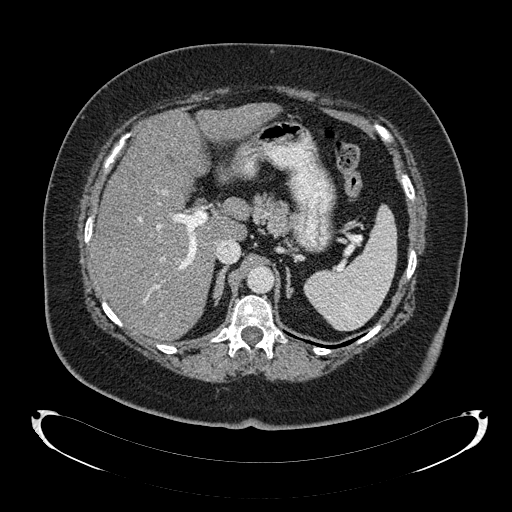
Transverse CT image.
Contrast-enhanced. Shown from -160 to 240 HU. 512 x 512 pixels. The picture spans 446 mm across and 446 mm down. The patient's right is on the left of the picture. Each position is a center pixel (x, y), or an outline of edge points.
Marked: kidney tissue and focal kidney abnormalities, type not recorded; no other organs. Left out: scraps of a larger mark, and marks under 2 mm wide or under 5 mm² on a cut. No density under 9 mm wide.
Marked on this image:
The slice lies above the level of the kidneys, by less than 3 cm; no kidney tissue is cut.